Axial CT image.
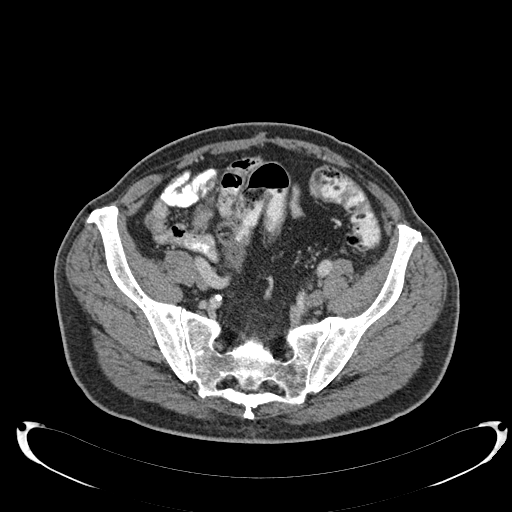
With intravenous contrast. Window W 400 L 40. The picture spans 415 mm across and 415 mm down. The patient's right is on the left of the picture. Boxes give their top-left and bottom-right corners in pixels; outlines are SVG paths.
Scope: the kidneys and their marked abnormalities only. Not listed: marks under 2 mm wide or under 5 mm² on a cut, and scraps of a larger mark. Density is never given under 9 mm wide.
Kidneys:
No kidney is on this slice, which lies about 8 cm below the level of the kidneys.